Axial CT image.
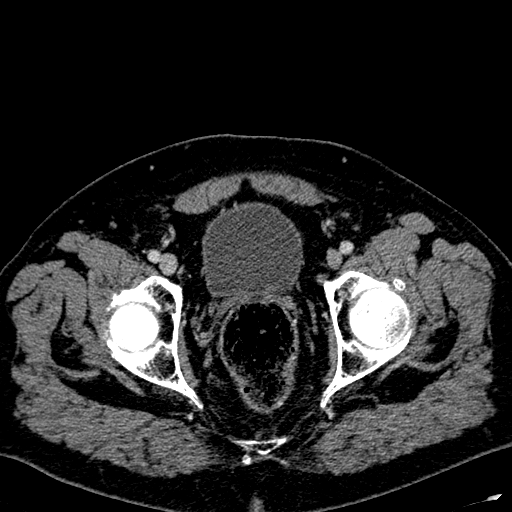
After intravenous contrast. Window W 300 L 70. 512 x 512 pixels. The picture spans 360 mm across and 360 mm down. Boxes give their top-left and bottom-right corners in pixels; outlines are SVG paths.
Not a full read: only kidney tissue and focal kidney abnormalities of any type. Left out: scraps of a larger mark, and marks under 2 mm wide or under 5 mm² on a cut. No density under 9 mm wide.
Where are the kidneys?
This slice is about 17 cm below the level of the kidneys and shows no kidney.
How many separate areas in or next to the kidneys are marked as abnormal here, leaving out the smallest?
None.